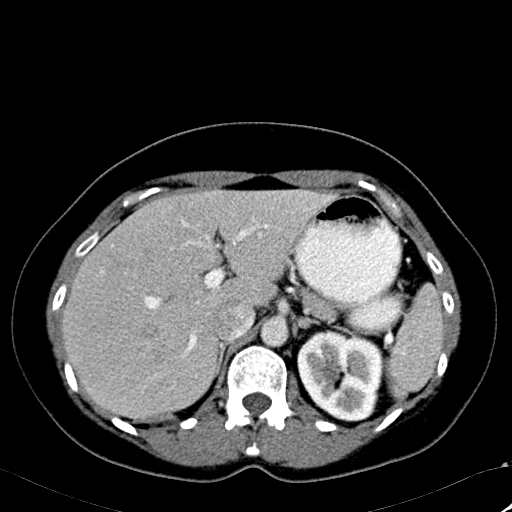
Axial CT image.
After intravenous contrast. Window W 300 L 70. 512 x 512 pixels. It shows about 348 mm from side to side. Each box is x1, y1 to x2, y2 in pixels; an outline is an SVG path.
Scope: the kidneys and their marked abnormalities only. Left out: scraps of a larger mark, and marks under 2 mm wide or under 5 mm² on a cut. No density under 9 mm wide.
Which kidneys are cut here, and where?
No right kidney on this image. Left kidney x1=296 y1=330 x2=384 y2=423, cut through its upper pole.
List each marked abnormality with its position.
No abnormality is recorded in the left kidney on this cut.